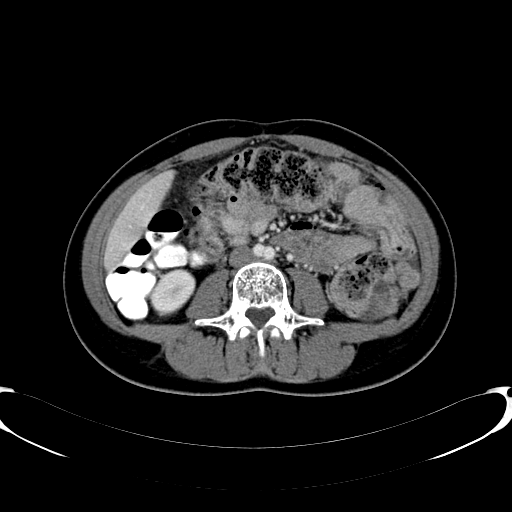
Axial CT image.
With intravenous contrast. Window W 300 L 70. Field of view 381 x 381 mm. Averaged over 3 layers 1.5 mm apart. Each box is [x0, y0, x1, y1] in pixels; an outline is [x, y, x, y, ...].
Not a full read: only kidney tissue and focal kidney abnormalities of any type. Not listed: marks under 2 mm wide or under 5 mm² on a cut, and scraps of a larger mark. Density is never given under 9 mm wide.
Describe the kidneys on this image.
Right kidney tissue: outline [177, 270, 186, 271, 192, 275, 194, 280, 194, 289, 190, 297, 180, 308, 173, 312, 162, 313, 154, 307, 151, 299, 152, 292, 166, 275], at the level of its lower pole. The left kidney is not seen on this cut.
The right kidney shows no marked focal lesion here.